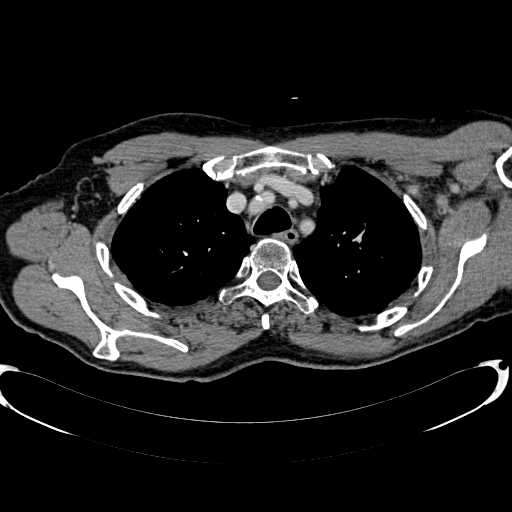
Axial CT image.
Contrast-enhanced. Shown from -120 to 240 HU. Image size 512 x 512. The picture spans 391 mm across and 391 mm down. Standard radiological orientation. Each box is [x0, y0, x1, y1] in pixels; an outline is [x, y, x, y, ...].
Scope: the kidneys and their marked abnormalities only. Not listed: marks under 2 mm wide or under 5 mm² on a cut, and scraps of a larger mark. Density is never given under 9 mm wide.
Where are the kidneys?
The slice lies above the level of the kidneys, by about 24 cm; no kidney tissue is cut.
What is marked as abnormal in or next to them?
None.